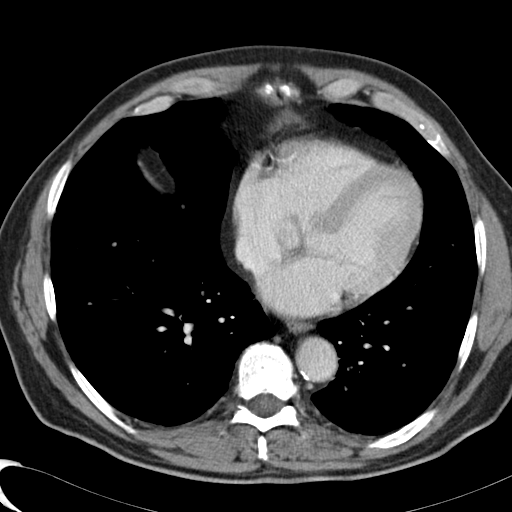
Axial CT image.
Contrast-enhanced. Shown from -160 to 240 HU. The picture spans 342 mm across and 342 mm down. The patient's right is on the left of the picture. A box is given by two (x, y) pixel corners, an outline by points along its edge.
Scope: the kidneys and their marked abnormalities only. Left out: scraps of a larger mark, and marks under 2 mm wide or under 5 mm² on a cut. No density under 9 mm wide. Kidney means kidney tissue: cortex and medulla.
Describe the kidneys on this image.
This slice is roughly 9 cm above the level of the kidneys and shows no kidney.